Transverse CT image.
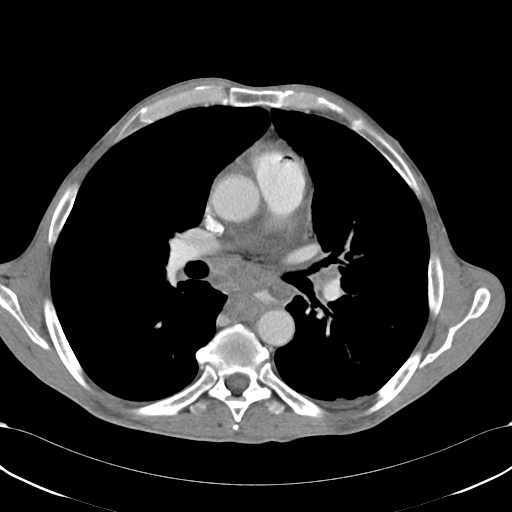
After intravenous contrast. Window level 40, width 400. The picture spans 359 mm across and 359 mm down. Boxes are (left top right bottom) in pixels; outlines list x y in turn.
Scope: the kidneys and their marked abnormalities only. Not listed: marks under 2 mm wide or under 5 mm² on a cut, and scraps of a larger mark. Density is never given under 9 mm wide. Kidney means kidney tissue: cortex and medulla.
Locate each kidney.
The slice lies above the level of the kidney, by about 18 cm; no kidney tissue is cut.
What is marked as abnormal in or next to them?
None.